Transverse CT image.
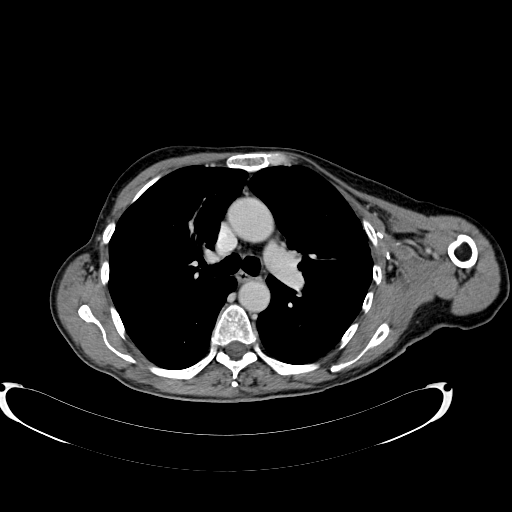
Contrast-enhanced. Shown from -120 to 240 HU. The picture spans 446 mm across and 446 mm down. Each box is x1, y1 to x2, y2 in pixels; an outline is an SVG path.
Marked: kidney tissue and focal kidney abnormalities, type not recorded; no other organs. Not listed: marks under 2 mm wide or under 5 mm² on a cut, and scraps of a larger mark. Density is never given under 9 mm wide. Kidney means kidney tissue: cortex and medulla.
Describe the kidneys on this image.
The slice lies above the level of the kidneys, by about 19 cm; no kidney tissue is cut.